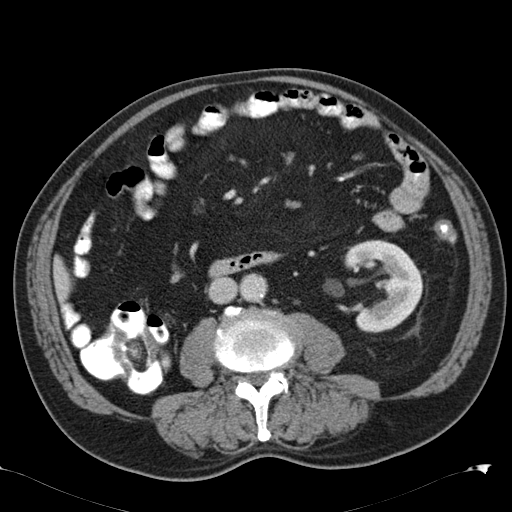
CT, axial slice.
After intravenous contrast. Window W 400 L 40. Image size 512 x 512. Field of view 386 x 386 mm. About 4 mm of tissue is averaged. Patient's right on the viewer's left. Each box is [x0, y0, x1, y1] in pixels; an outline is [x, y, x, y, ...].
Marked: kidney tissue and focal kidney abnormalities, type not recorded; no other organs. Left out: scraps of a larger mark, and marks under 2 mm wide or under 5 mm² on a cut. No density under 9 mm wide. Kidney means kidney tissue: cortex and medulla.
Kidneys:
The right renal fossa holds no kidney. Left kidney tissue: [344, 238, 424, 334], at the level of its middle third.